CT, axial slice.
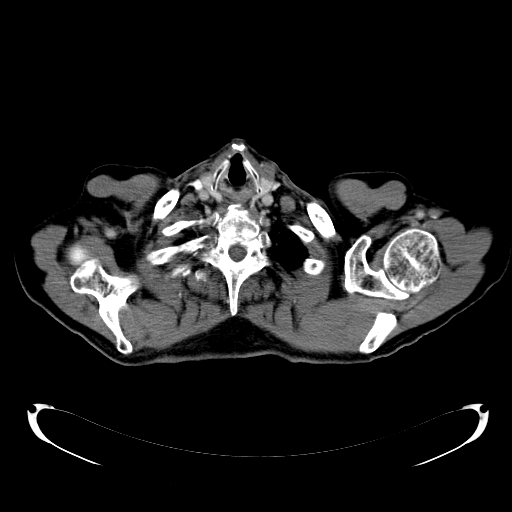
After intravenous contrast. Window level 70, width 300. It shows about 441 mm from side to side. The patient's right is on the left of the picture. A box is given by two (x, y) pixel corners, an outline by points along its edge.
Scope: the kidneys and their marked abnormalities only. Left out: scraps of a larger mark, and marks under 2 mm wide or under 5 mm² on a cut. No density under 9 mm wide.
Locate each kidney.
This slice is about 26 cm above the level of the kidneys and shows no kidney.
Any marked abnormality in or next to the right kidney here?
No.
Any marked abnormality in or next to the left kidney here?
No.